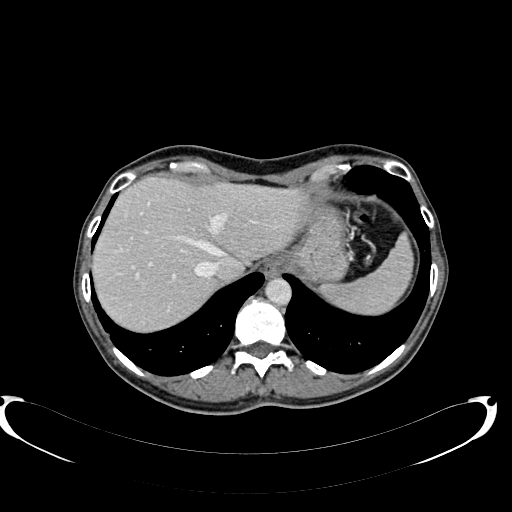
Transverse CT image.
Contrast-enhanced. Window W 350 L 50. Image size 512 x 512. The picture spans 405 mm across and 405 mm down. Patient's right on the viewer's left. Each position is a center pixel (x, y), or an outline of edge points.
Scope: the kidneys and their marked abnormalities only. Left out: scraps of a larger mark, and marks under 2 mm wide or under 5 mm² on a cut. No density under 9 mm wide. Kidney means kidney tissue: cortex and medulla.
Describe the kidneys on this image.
No kidney is on this slice, which lies roughly 3 cm above the level of the kidney.